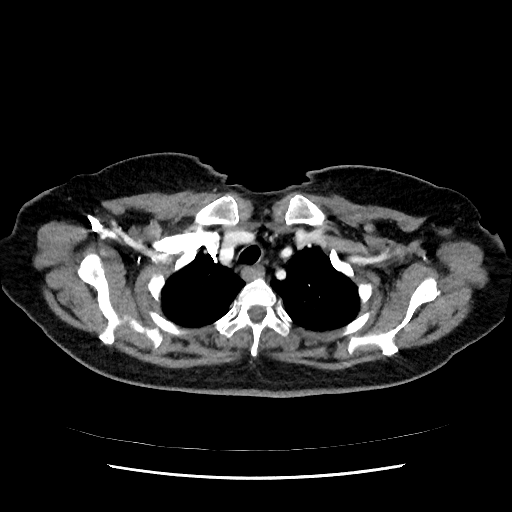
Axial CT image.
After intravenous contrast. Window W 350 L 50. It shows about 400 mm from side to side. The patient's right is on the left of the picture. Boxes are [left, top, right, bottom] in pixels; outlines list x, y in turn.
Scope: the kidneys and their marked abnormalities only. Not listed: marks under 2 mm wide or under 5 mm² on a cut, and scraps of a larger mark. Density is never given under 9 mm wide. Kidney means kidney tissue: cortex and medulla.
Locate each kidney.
No kidney is on this slice, which lies about 19 cm above the level of the kidneys.
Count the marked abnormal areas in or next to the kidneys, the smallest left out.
None.